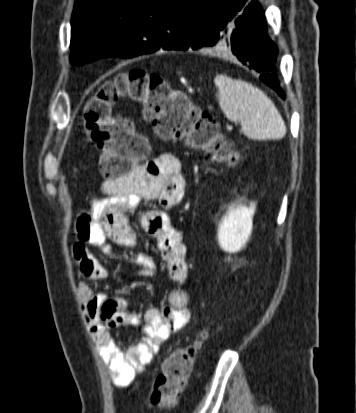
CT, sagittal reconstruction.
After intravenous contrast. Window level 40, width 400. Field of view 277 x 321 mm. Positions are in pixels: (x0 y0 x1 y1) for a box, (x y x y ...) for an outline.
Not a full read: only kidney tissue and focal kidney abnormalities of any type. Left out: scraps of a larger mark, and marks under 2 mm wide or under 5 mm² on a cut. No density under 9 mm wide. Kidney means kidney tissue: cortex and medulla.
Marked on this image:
Left kidney (215 199 258 256).
Left renal focal lesion, at (240 244 246 250); seen only at its margin on this cut.